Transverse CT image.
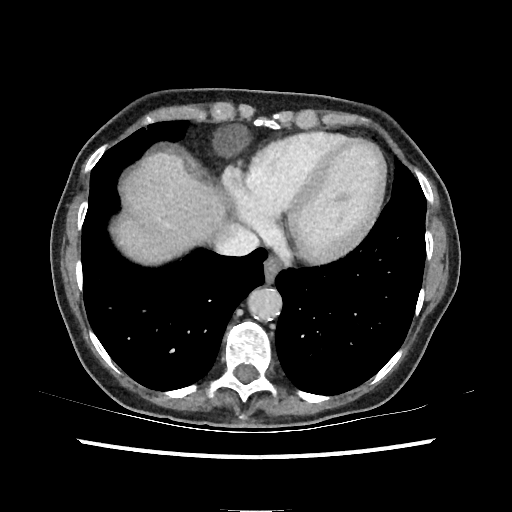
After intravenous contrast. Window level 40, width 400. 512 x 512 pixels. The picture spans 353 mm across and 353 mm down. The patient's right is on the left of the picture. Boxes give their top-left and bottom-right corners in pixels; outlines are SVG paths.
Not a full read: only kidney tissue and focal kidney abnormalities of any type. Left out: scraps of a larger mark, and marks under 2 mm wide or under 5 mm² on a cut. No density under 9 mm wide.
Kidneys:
No kidney is on this slice, which lies roughly 6 cm above the level of the kidneys.